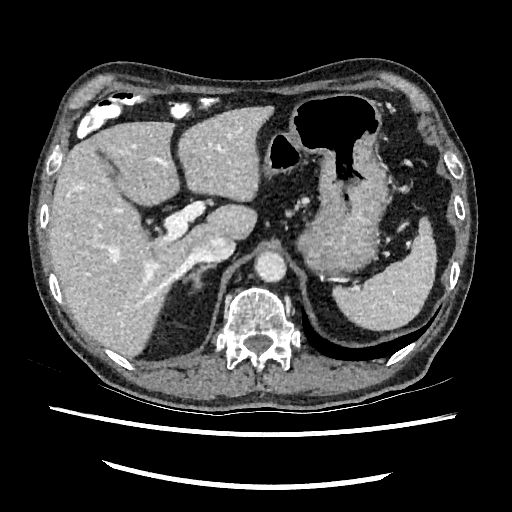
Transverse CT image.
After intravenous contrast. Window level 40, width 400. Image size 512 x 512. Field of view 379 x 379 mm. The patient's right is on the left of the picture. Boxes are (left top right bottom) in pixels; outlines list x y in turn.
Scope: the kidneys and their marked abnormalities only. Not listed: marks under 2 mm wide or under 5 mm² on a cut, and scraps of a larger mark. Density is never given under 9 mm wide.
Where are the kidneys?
The slice lies above the level of the kidneys, by less than 3 cm; no kidney tissue is cut.
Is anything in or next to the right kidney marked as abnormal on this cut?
No.
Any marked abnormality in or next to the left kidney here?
No.